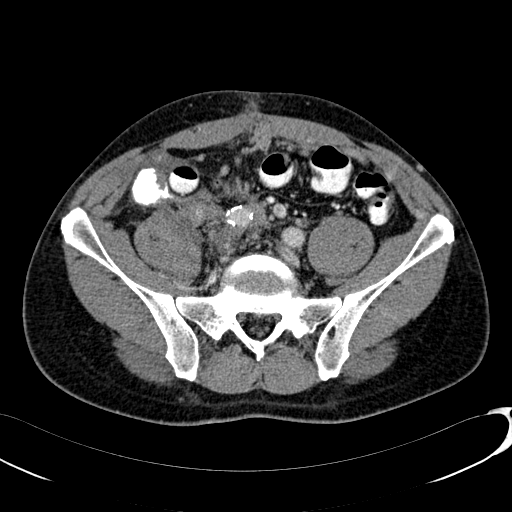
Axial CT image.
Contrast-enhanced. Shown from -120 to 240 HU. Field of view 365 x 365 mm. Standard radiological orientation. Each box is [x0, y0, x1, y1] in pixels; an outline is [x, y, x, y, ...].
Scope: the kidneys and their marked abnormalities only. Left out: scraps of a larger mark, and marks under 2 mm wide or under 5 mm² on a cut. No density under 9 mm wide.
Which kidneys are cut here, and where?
This slice is roughly 8 cm below the level of the kidneys and shows no kidney.
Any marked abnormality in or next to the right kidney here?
No.
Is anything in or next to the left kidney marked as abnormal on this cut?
No.